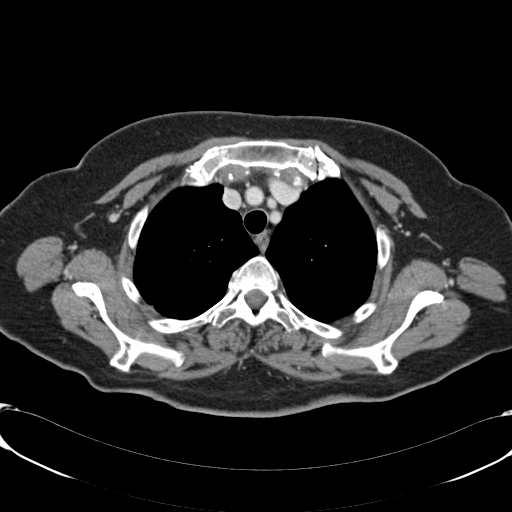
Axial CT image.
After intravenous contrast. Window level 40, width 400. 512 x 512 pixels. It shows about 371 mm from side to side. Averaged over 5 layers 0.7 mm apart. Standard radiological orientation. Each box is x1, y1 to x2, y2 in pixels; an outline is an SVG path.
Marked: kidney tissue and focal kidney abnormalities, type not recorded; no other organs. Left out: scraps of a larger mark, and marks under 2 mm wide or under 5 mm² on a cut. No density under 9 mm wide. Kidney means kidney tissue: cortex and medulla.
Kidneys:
The slice lies above the level of the kidneys, by about 20 cm; no kidney tissue is cut.